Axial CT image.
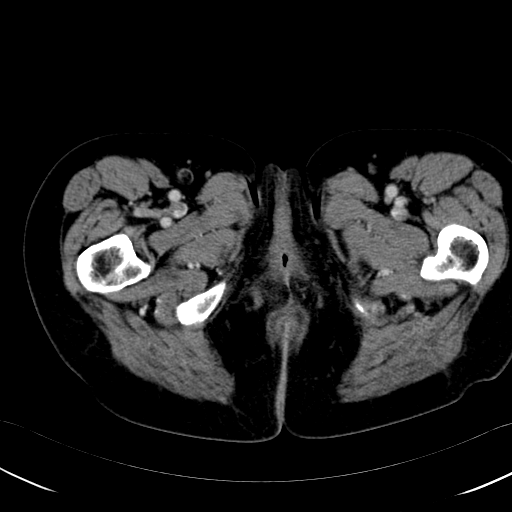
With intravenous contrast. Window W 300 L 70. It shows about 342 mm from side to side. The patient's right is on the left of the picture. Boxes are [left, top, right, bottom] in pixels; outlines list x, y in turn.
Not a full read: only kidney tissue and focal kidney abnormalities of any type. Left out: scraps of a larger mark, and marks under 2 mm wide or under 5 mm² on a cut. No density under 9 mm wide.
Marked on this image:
The slice lies below the level of the kidneys, by about 20 cm; no kidney tissue is cut.